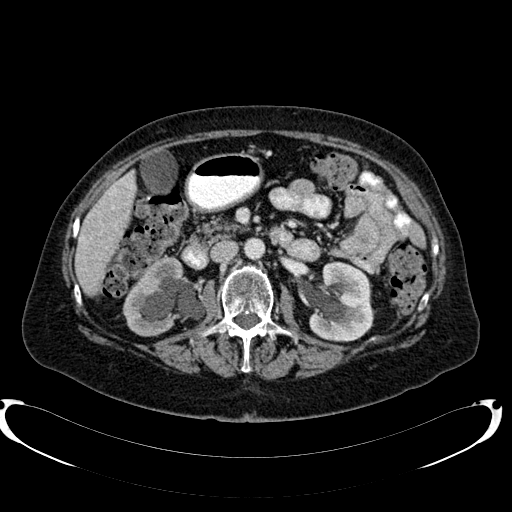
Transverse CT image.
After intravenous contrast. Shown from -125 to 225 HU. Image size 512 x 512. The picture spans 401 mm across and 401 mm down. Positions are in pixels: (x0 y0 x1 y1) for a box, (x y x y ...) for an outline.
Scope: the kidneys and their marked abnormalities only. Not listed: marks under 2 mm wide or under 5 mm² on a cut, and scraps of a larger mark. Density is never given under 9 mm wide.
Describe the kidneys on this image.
Right kidney tissue: (121 255 185 339). The left renal parenchyma is at (307 260 375 343), cut through its middle third.
No focal abnormality is marked in either kidney on this image.